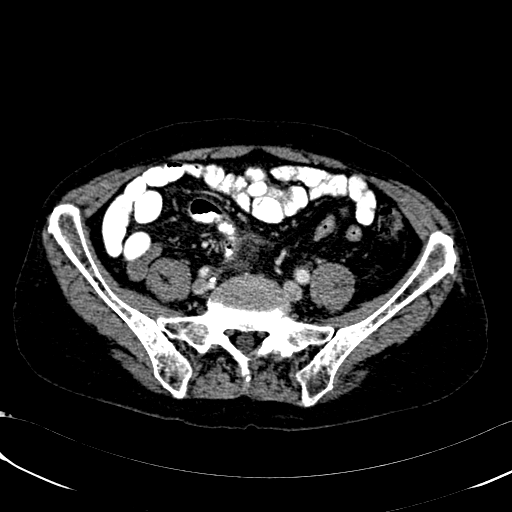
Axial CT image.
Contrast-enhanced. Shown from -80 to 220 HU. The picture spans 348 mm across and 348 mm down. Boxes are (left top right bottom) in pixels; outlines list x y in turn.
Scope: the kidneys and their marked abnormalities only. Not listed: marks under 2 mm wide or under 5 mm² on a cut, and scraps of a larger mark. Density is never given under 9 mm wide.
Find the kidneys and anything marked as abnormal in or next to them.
This slice is about 5 cm below the level of the kidneys and shows no kidney.